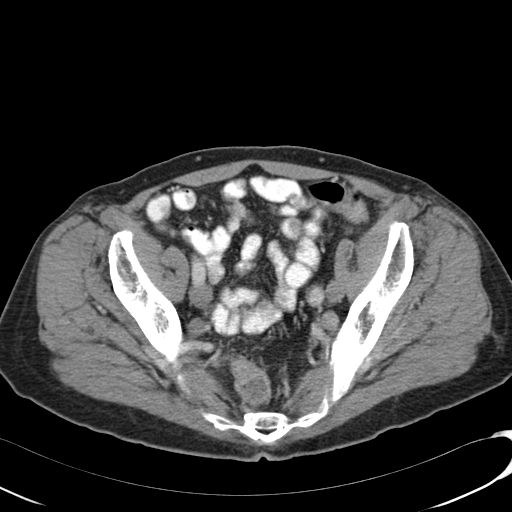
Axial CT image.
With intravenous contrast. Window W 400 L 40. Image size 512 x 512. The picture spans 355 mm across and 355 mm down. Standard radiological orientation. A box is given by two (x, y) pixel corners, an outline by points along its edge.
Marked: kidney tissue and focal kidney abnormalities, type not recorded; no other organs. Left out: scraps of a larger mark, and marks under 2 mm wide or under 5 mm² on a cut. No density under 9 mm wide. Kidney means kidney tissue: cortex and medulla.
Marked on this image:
The slice lies below the level of the kidneys, by roughly 11 cm; no kidney tissue is cut.